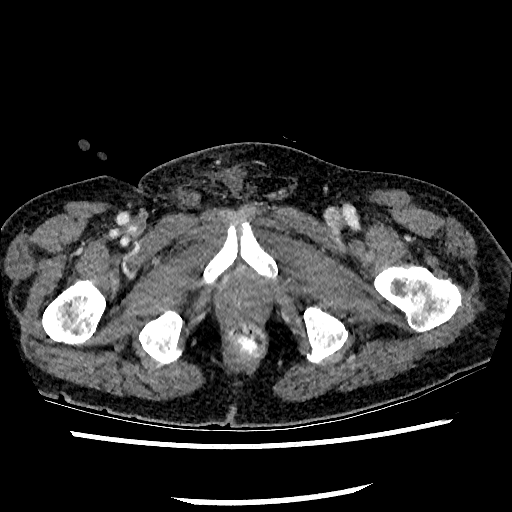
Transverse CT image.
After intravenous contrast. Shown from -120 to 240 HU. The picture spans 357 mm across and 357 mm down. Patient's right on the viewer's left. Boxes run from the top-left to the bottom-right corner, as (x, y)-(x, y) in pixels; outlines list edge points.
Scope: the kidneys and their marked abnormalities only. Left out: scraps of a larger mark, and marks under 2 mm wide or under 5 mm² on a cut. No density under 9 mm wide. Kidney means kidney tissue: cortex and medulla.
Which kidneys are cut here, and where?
The slice lies below the level of the kidneys, by roughly 15 cm; no kidney tissue is cut.
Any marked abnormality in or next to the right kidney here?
No.
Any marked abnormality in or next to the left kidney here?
No.